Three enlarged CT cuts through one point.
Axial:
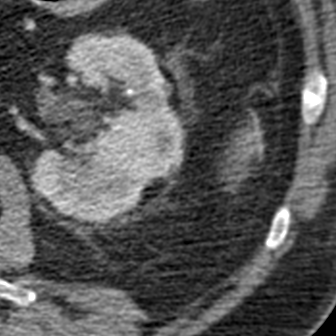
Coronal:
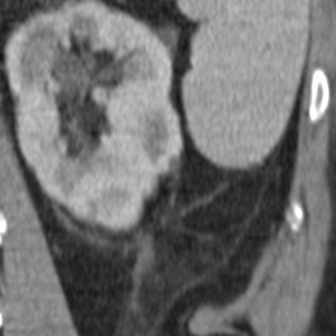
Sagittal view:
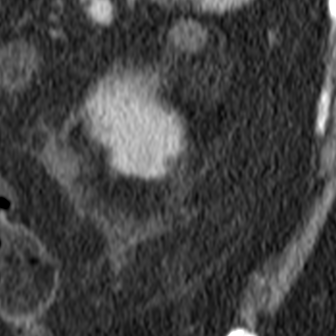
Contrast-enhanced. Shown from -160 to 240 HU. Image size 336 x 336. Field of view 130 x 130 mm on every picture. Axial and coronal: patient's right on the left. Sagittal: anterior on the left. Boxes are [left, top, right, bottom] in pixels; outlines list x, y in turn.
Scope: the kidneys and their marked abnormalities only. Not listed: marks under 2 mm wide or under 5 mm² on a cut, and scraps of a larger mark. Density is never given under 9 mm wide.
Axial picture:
Left kidney tissue: [27, 33, 187, 226].
8 x 6 mm focal lesion of the left kidney, posterolateral part, at [163, 161, 184, 184].
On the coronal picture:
Left kidney tissue: outline [78, 0, 98, 0, 125, 14, 131, 15, 139, 22, 146, 23, 154, 32, 161, 36, 161, 39, 164, 42, 169, 43, 171, 47, 170, 53, 173, 62, 171, 94, 173, 106, 181, 129, 182, 153, 177, 161, 173, 161, 168, 166, 168, 172, 159, 180, 155, 188, 155, 192, 144, 200, 143, 208, 137, 221, 133, 227, 126, 231, 116, 231, 79, 217, 64, 205, 49, 197, 29, 167, 22, 153, 17, 137, 17, 106, 9, 88, 7, 68, 5, 64, 5, 51, 10, 39, 19, 26, 32, 16, 52, 12, 70, 5].
- Left renal focal lesion, at [160, 24, 175, 44]; seen only at its margin on this cut.
- 7 x 6 mm focal lesion of the left kidney, lateral part, at [164, 158, 184, 180].
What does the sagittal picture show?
Left kidney tissue: [82, 73, 186, 185].
- 9 x 6 mm focal lesion of the left kidney, posterior part, at [160, 154, 181, 180].
- Focal lesion of the left kidney, upper pole, 13 x 12 mm, at [172, 16, 204, 52].
The focal lesion at [163, 161, 184, 184] (axial), [164, 158, 184, 180] (coronal) and [160, 154, 181, 180] (sagittal) is one and the same: left kidney, posterolateral mid portion, 7 mm wide, 7 mm deep and 8 mm tall on these cuts.